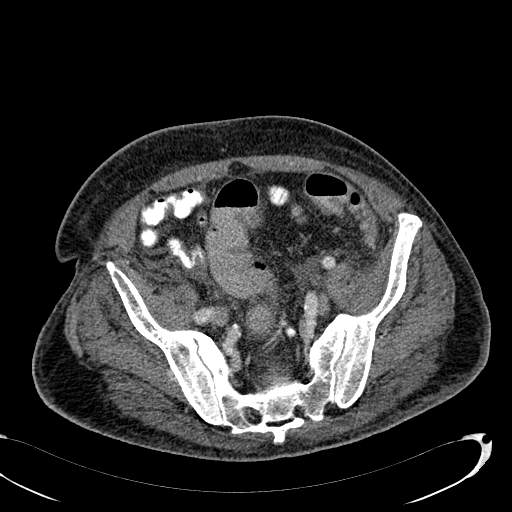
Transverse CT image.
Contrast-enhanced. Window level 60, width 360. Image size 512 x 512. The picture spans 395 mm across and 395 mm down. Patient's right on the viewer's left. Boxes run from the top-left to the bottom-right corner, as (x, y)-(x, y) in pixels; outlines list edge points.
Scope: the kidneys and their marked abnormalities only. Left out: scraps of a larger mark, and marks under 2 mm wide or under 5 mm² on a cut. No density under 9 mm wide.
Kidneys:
This slice is roughly 5 cm below the level of the kidneys and shows no kidney.